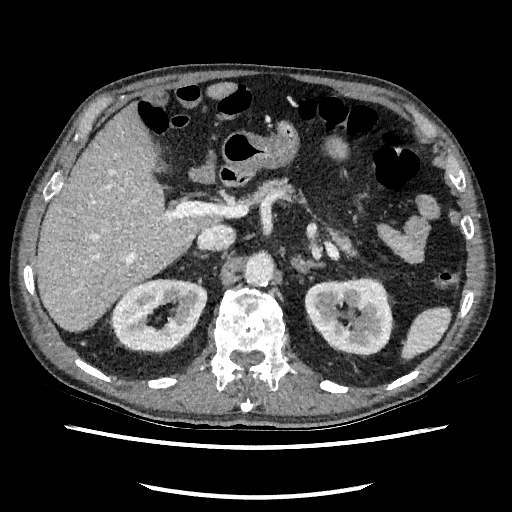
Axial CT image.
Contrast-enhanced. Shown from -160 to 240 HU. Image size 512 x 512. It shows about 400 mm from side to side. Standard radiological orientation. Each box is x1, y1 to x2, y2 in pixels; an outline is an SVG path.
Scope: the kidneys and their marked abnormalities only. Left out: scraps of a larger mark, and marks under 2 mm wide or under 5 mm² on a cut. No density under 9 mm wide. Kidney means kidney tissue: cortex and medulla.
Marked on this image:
Right kidney tissue: x1=111 y1=278 x2=209 y2=354. The left renal parenchyma is at x1=303 y1=277 x2=394 y2=357.
No focal abnormality is recorded in either kidney on this cut.